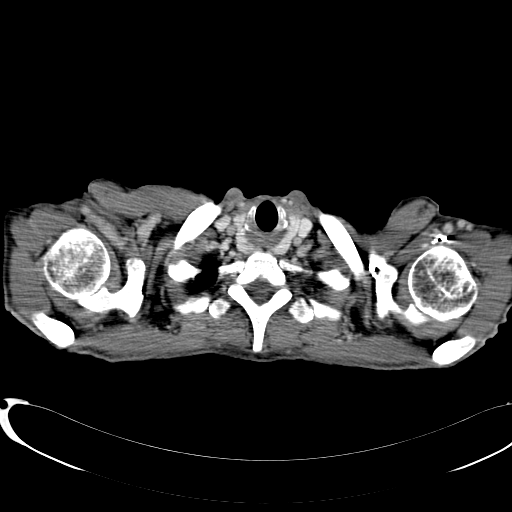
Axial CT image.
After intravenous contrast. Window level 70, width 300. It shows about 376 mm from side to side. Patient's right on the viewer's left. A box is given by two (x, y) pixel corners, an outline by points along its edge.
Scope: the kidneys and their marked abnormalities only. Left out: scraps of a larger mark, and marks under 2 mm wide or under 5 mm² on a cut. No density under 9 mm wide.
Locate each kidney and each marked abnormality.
This slice is roughly 26 cm above the level of the kidneys and shows no kidney.